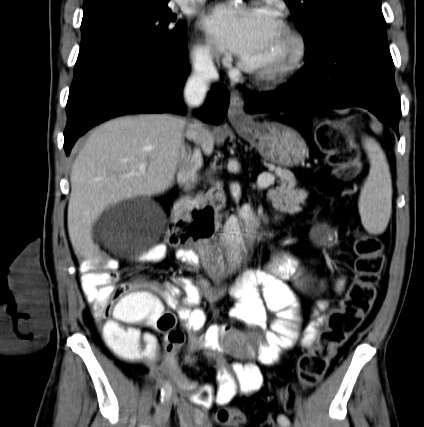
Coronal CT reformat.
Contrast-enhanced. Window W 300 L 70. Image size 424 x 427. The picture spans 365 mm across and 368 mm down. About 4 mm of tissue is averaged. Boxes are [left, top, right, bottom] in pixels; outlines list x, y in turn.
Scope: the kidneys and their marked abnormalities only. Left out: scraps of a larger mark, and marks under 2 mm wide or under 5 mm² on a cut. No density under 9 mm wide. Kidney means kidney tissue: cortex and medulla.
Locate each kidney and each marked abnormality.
On the right, this cut meets only the lesion; it joins the kidney tissue on other slices. On the left, this cut meets only the lesion; it joins the kidney tissue on other slices.
Lesion of the right kidney, 63 x 52 mm, outline [138, 195, 151, 195, 153, 199, 164, 209, 167, 216, 167, 224, 163, 236, 147, 254, 133, 260, 126, 260, 124, 258, 112, 254, 98, 240, 96, 237, 96, 224, 99, 216, 106, 210, 110, 204]; mean about 15 HU, near water density. Lesion of the left kidney, 22 x 22 mm, outline [318, 223, 328, 224, 333, 228, 335, 232, 334, 240, 329, 247, 324, 248, 316, 246, 310, 240, 310, 232, 312, 227, 315, 224]; attenuation near 25 HU.
Impression: two marked lesions on this image, the largest 63 x 52 mm on the right.